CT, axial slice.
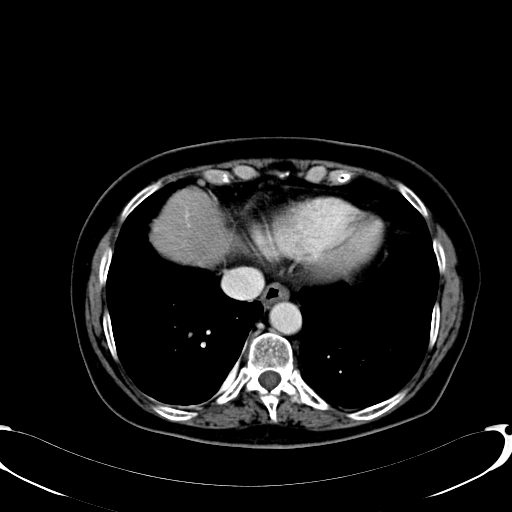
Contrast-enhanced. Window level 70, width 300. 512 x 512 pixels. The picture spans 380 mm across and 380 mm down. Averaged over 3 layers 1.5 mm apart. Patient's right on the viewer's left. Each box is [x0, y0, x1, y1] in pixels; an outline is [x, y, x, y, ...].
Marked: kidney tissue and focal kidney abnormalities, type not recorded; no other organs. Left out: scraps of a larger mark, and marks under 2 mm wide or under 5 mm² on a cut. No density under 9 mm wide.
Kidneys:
This slice is roughly 6 cm above the level of the kidneys and shows no kidney.